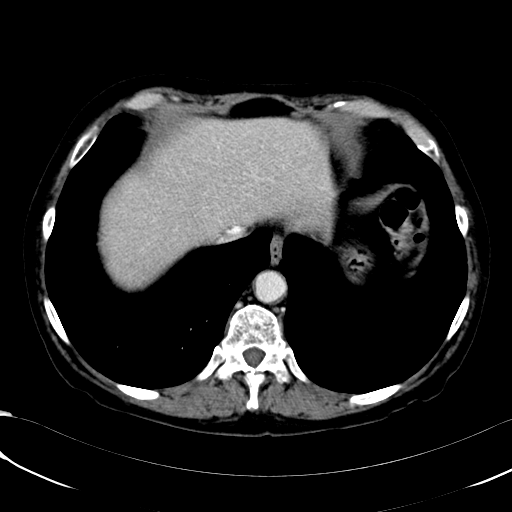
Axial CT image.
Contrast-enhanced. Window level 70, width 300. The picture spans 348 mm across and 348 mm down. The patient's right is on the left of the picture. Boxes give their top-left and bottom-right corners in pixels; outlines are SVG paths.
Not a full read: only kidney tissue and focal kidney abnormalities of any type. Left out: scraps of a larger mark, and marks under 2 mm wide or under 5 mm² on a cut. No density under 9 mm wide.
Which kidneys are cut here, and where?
This slice is roughly 4 cm above the level of the kidneys and shows no kidney.
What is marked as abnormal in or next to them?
None.